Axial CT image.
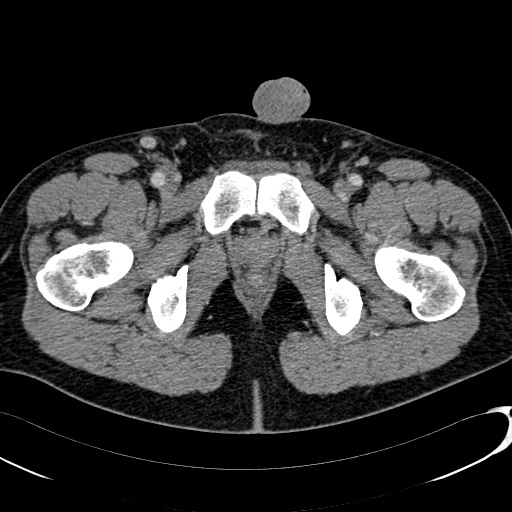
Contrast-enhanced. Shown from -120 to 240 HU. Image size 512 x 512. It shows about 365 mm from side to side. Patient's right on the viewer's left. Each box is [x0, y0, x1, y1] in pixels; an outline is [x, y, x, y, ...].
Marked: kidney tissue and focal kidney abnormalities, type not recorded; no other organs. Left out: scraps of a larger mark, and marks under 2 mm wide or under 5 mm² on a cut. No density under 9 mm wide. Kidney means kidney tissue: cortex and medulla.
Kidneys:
No kidney is on this slice, which lies about 22 cm below the level of the kidneys.